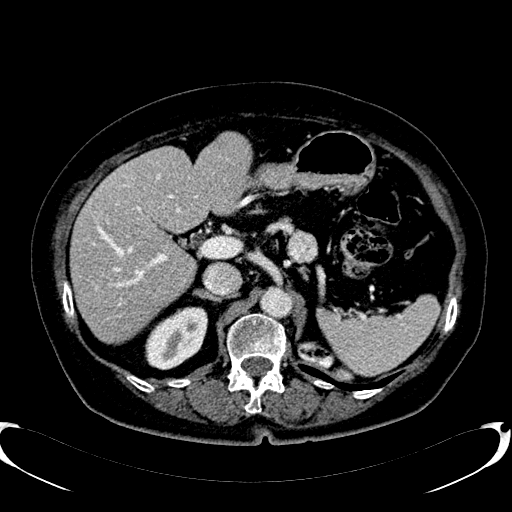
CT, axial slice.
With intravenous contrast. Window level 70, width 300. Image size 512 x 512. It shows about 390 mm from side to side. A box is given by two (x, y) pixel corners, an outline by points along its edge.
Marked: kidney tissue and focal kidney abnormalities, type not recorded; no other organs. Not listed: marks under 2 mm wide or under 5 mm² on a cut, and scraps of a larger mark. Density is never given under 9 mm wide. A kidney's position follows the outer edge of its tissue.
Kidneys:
Right kidney tissue: outline (185, 309) (201, 309) (205, 311) (207, 324) (201, 348) (192, 356) (183, 361) (181, 364) (174, 366) (173, 368) (170, 368) (170, 370) (158, 369) (148, 362) (148, 339) (150, 338) (152, 331) (160, 323) (171, 318) (177, 312), cut through its upper pole. No left kidney on this image.
No focal abnormality is recorded in the right kidney on this cut.